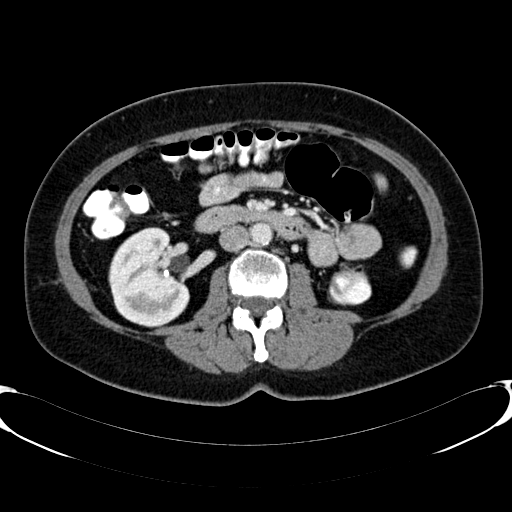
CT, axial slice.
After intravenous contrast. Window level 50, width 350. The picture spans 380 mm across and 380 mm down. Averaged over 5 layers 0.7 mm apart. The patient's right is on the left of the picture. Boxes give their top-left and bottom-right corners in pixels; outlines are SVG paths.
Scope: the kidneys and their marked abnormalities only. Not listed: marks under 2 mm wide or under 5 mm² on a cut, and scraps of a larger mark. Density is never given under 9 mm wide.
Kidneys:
Right kidney tissue: x1=108 y1=225 x2=192 y2=329; the slice crosses its interpolar region. There is no left kidney.
The right kidney shows no marked lesion here.